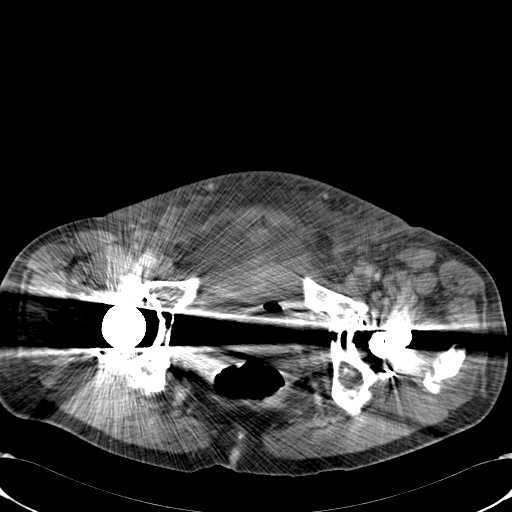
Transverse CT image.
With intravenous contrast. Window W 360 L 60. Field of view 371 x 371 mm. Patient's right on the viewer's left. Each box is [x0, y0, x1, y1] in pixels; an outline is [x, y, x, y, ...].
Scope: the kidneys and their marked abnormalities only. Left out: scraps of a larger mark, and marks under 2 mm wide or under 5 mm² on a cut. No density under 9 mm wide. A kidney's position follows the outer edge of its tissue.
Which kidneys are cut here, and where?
The slice lies below the level of the kidneys, by about 16 cm; no kidney tissue is cut.
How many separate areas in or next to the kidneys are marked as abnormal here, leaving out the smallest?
None.